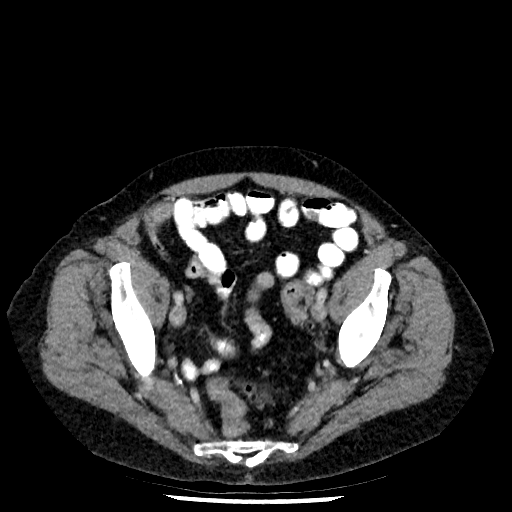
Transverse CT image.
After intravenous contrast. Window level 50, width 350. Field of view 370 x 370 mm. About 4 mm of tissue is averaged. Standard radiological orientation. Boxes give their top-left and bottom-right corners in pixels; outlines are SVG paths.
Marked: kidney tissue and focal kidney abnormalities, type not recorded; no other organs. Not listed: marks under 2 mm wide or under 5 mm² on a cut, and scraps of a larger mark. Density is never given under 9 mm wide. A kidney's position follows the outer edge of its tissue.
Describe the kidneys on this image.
The slice lies below the level of the kidneys, by about 9 cm; no kidney tissue is cut.